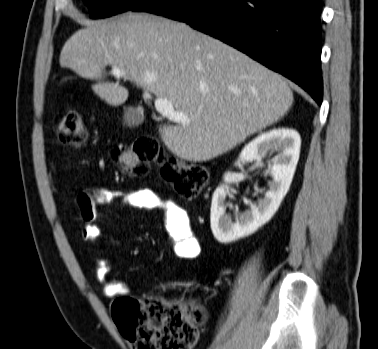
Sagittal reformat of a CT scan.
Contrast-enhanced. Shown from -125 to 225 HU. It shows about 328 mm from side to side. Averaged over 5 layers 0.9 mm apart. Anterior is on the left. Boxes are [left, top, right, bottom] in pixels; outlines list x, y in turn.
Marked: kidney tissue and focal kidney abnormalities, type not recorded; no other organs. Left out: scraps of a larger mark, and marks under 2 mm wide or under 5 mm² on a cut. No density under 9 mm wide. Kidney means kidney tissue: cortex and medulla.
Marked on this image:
Right kidney tissue: [208, 126, 303, 244].
No lesion is recorded in the right kidney on this cut.